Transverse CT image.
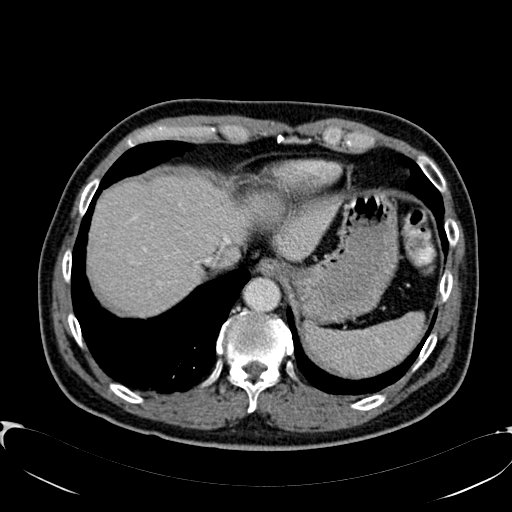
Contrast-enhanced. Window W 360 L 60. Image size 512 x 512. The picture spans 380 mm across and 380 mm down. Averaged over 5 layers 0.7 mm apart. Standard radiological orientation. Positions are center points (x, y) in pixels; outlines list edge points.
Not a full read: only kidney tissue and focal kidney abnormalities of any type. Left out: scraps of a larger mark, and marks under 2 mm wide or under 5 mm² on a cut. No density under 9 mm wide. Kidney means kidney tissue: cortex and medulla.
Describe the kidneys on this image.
No kidney is on this slice, which lies about 4 cm above the level of the kidney.